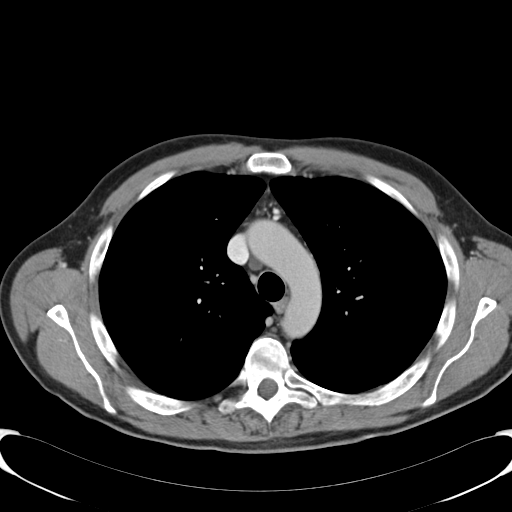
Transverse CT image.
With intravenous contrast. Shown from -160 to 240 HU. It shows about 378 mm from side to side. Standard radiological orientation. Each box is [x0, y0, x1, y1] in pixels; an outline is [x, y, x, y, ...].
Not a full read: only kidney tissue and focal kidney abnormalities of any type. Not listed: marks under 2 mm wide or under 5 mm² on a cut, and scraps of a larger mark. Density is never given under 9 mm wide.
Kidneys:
This slice is roughly 21 cm above the level of the kidney and shows no kidney.